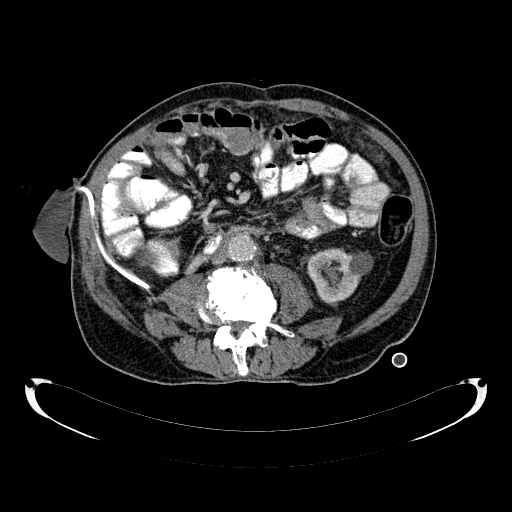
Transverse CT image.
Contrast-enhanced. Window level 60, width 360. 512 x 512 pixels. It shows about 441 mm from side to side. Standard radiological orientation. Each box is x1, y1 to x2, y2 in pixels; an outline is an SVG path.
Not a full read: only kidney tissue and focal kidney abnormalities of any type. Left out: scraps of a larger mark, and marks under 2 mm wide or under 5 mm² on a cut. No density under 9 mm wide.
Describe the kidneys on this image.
On the right, this cut meets only the focal lesion; it joins the kidney tissue on other slices. Left kidney tissue: outline M324 249H343L348 253H356L348 267L349 270L353 274L362 276L358 289L350 297L333 305H327L320 300L316 291V286L308 274V263L311 257Z; the slice crosses its lower third.
Focal lesion of the right kidney, 21 x 18 mm, at x1=135 y1=242 x2=159 y2=266; attenuation near 35 HU. 16 x 7 mm focal lesion of the left kidney, medial part, at x1=299 y1=254 x2=312 y2=274. Focal lesion of the left kidney, lateral part, 23 x 20 mm, at x1=347 y1=252 x2=375 y2=277; about 15 HU inside, near water density.